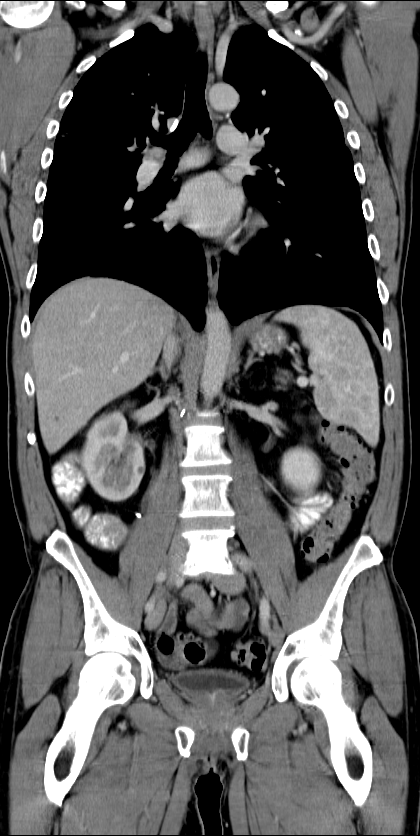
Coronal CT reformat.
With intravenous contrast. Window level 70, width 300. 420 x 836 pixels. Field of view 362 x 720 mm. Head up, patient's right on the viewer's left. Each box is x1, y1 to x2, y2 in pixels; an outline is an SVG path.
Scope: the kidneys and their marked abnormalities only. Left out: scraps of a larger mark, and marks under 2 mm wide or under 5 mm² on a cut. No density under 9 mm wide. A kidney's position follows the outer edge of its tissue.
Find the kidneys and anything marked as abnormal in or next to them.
Right kidney tissue: outline M111 412H120L125 417L128 427V434L126 436L128 441L124 444L126 445H131L134 443V441L143 439L142 442L145 466L141 467L138 470V472L144 474L135 493L123 502H110L104 500L95 492L82 470L83 449L89 427L98 418L104 414Z. Left kidney tissue: outline M297 446H306L313 450L317 454L322 465V475L320 477V481L316 488L313 490L291 489L282 477L281 461L283 455L290 448H294Z.
1.6 x 1.0 cm focal lesion of the right kidney, medial part, at x1=123 y1=433 x2=142 y2=447; attenuation near 60 HU, lower than the kidney tissue beside it (about 110 HU).
The right kidney has a focal lesion of 0.9 x 0.6 cm, medial part, at x1=136 y1=466 x2=147 y2=475.
No focal lesion is recorded in the left kidney on this cut.